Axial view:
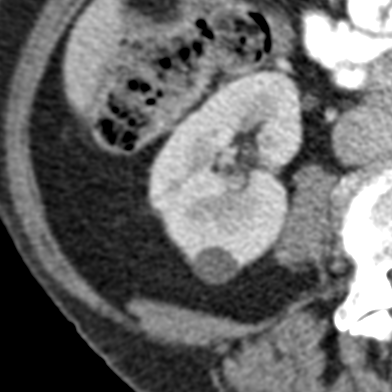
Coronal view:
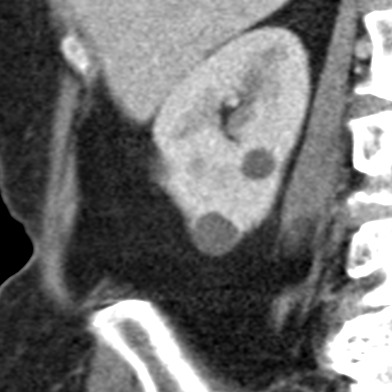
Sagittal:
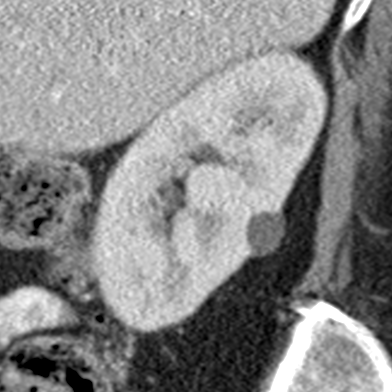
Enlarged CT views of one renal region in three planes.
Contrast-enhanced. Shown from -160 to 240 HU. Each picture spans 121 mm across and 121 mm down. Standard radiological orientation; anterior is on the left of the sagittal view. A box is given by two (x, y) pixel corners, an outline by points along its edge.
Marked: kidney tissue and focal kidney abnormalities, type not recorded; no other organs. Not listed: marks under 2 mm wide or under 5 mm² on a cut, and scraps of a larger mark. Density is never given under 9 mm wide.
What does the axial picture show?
Right kidney tissue: outline (255, 73) (279, 73) (294, 87) (295, 92) (299, 95) (299, 101) (302, 106) (300, 148) (289, 162) (273, 169) (285, 195) (285, 211) (282, 226) (272, 244) (260, 256) (243, 267) (239, 267) (232, 256) (220, 247) (205, 249) (195, 258) (188, 260) (184, 250) (171, 236) (162, 218) (152, 210) (150, 184) (152, 165) (159, 158) (165, 144) (171, 139) (174, 131) (189, 116) (204, 106) (218, 90).
Focal abnormality of the right kidney, posterior part, 15 mm, at (189, 245)-(241, 284); average density 20 HU, close to water in density.
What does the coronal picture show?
Right kidney tissue: outline (259, 27) (289, 27) (291, 29) (306, 55) (309, 70) (309, 93) (297, 139) (283, 168) (282, 176) (271, 205) (252, 227) (243, 235) (239, 235) (236, 227) (229, 220) (214, 212) (206, 214) (191, 223) (189, 214) (166, 184) (170, 174) (170, 166) (158, 152) (155, 140) (155, 120) (159, 115) (165, 98) (185, 76) (232, 41).
Focal abnormality of the right kidney, at (155, 157)-(172, 181); only its edge is cut here. 14 mm focal abnormality of the right kidney, at (190, 210)-(240, 257). Focal abnormality of the right kidney, medial part, 11 mm, at (239, 147)-(277, 182).
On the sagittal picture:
Right kidney tissue: outline (270, 52) (293, 55) (308, 62) (320, 80) (326, 92) (327, 110) (319, 136) (310, 153) (304, 159) (285, 197) (282, 210) (258, 214) (250, 220) (247, 228) (247, 239) (251, 254) (239, 265) (234, 273) (224, 280) (191, 314) (181, 321) (147, 332) (134, 329) (119, 320) (109, 306) (99, 281) (94, 259) (96, 227) (108, 181) (128, 148) (175, 103) (217, 74).
16 mm focal abnormality of the right kidney, posterior mid portion, at (244, 210)-(285, 258).
Axial (189, 245)-(241, 284), coronal (190, 210)-(240, 257) and sagittal (244, 210)-(285, 258) show the same focal abnormality: right kidney, posterior mid portion, transverse 15 mm, AP 11 mm, craniocaudal 14 mm.